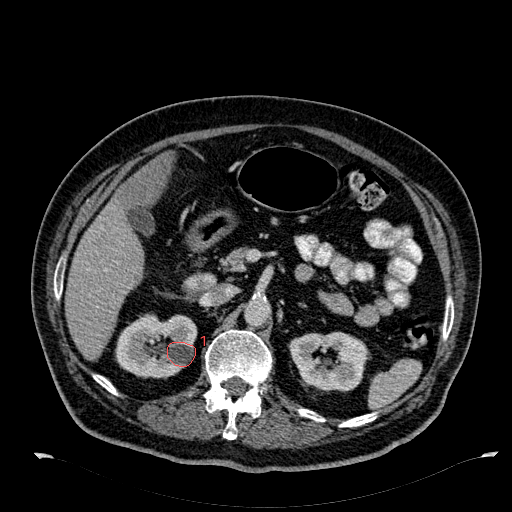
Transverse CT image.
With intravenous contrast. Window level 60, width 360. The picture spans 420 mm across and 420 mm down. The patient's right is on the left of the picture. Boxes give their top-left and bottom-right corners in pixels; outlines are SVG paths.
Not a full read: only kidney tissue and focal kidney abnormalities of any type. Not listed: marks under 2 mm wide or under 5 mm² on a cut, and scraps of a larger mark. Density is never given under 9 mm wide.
Right kidney tissue: outline M148 315H153L160 322H165L168 319L175 316H185L189 318L196 326V339L193 347L184 344H174L171 337L164 334L161 335L157 339L151 340L144 347L145 352L153 357L159 359L161 357L169 356L176 364L184 365L180 372L168 378L138 377L136 374L128 372L124 369L117 359L118 340L122 333L130 324Z. Left kidney tissue: x1=288 y1=330 x2=369 y2=393.
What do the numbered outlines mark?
1. The right kidney has a lesion of 2.1 x 2.0 cm, medial part, about 10 HU inside, close to water in density.